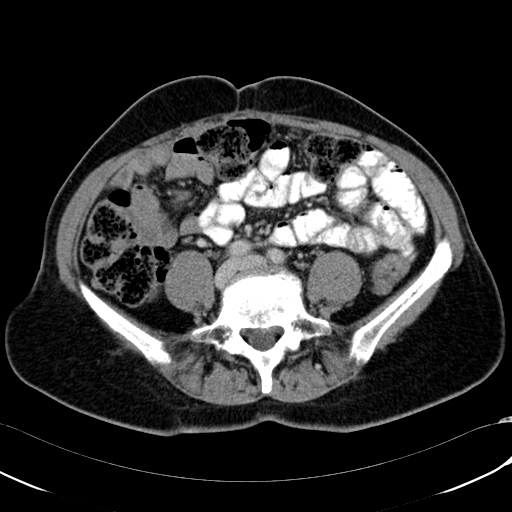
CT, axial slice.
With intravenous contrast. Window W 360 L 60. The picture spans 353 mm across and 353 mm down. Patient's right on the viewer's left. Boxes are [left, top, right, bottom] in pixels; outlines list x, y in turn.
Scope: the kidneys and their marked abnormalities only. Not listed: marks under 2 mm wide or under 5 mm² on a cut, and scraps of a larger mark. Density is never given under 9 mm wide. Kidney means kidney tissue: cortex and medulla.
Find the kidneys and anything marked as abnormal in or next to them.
No kidney is on this slice, which lies roughly 3 cm below the level of the kidneys.